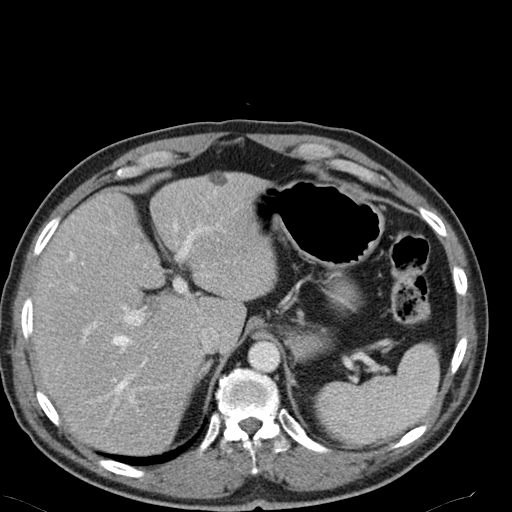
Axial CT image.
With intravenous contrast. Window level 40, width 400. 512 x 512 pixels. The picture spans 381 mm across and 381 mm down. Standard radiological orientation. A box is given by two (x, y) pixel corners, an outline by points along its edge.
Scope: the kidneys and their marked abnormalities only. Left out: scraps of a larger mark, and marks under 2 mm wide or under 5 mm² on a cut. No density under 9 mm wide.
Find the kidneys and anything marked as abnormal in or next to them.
The slice lies above the level of the kidneys, by about 3 cm; no kidney tissue is cut.